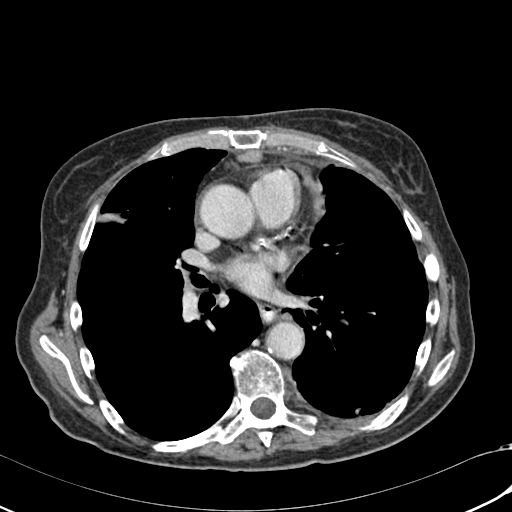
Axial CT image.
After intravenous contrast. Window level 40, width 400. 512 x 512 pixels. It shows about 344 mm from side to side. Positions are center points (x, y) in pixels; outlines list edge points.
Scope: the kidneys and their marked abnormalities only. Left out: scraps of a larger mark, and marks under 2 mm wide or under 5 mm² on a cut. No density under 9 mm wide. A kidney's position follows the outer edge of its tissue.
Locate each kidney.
This slice is about 11 cm above the level of the kidneys and shows no kidney.
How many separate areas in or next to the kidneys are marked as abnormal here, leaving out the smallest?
None.